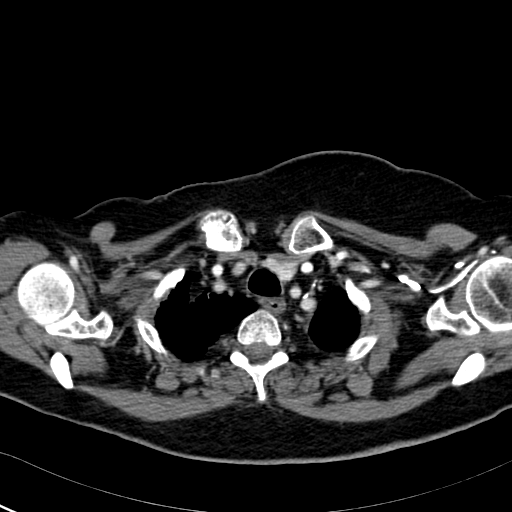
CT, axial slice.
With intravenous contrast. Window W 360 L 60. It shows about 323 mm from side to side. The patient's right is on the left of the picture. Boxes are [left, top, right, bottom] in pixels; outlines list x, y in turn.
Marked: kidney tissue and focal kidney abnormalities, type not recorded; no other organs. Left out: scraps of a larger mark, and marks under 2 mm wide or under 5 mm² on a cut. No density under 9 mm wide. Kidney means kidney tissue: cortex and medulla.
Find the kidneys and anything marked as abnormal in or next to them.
No kidney is on this slice, which lies about 24 cm above the level of the kidneys.